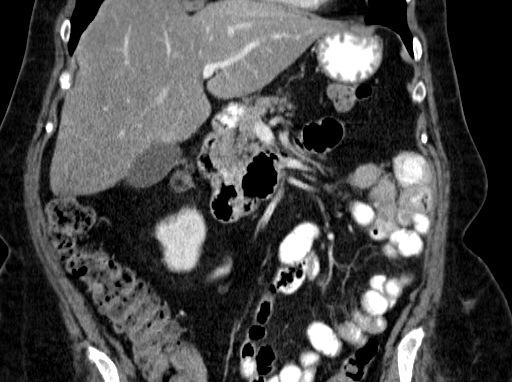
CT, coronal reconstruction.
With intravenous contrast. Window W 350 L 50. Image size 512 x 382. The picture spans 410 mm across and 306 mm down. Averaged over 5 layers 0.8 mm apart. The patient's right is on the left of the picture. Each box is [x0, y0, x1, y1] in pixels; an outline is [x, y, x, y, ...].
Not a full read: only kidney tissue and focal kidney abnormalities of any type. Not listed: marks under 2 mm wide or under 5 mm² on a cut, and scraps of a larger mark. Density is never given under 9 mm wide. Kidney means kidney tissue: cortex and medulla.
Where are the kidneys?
Right kidney tissue: outline [184, 210, 188, 210, 190, 212, 195, 211, 199, 214, 205, 230, 205, 236, 202, 243, 202, 249, 198, 258, 195, 260, 193, 266, 188, 269, 171, 269, 165, 259, 166, 251, 163, 248, 163, 243, 156, 230, 161, 224, 175, 220]. No left kidney on this image.
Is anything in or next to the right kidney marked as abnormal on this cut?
No. No focal abnormality is marked in the right kidney on this image.
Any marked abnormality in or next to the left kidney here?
No.